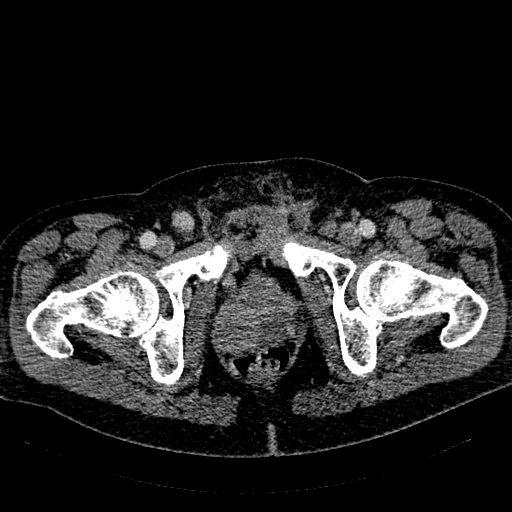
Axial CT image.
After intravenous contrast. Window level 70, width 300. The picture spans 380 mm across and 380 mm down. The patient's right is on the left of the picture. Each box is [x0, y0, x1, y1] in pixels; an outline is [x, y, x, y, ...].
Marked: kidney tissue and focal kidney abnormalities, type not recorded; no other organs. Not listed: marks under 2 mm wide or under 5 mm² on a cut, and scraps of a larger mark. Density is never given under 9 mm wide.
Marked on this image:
No kidney is on this slice, which lies roughly 18 cm below the level of the kidneys.